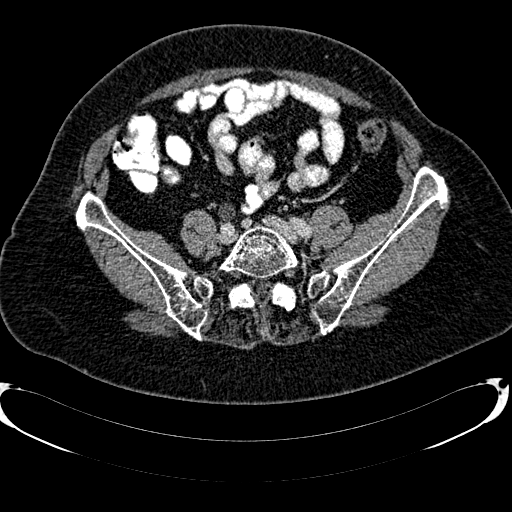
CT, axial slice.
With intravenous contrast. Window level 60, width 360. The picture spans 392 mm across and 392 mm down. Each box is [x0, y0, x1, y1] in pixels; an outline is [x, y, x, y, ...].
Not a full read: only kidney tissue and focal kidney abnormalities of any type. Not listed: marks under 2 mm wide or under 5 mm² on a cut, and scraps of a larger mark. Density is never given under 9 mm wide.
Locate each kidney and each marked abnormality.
The slice lies below the level of the kidneys, by roughly 6 cm; no kidney tissue is cut.